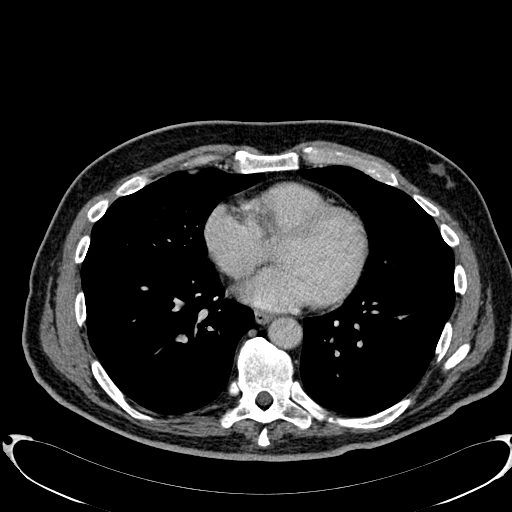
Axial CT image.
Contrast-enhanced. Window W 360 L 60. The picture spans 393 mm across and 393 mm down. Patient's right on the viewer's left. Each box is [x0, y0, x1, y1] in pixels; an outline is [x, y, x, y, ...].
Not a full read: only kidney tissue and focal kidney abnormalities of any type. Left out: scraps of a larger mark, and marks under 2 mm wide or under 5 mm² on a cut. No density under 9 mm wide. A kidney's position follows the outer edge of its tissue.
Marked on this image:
This slice is about 12 cm above the level of the kidneys and shows no kidney.